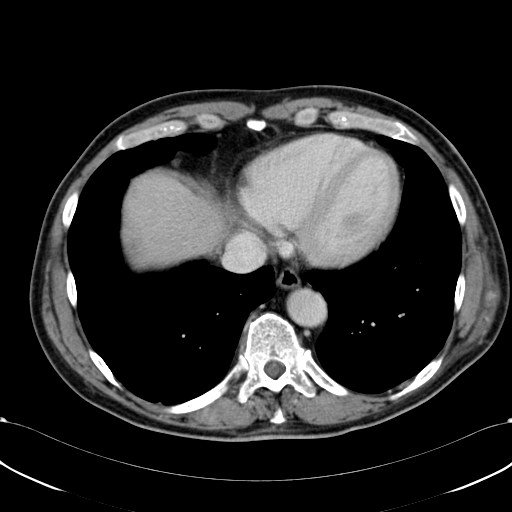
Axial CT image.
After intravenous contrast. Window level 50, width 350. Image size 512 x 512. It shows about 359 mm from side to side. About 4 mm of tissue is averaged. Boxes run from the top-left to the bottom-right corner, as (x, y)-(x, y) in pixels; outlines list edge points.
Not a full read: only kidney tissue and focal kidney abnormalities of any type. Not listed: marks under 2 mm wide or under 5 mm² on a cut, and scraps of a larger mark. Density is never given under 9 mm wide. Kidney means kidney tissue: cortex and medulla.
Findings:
No kidney is on this slice, which lies roughly 8 cm above the level of the kidneys.